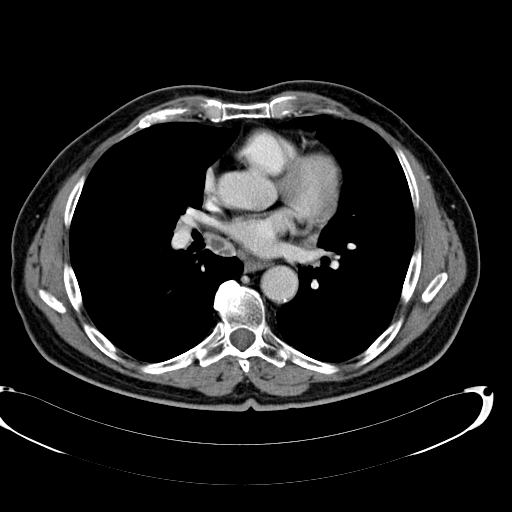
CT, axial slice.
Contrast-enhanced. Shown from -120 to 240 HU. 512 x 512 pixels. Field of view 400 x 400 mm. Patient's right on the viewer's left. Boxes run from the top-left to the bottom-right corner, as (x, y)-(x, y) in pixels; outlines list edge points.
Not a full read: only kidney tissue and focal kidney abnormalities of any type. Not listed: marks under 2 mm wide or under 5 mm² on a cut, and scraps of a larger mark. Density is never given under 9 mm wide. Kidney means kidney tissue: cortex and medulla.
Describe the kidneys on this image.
No kidney is on this slice, which lies roughly 14 cm above the level of the kidney.